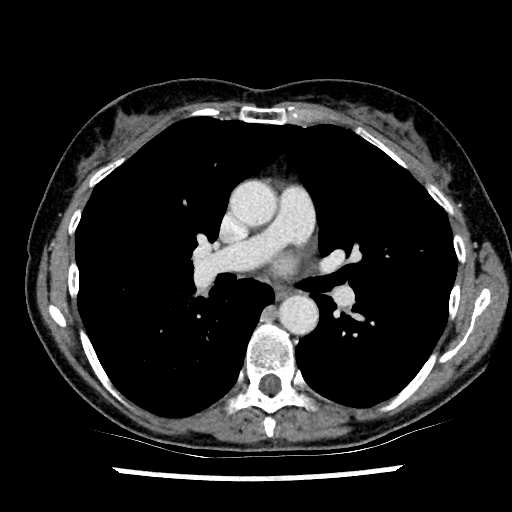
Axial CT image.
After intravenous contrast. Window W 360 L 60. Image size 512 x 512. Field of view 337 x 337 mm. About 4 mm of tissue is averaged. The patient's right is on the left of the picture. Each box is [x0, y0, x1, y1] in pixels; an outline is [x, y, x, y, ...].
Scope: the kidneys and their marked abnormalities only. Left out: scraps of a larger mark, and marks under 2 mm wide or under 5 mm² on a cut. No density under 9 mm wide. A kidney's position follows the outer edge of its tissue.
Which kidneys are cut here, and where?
The slice lies above the level of the kidneys, by about 14 cm; no kidney tissue is cut.
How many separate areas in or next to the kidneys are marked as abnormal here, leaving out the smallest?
None.